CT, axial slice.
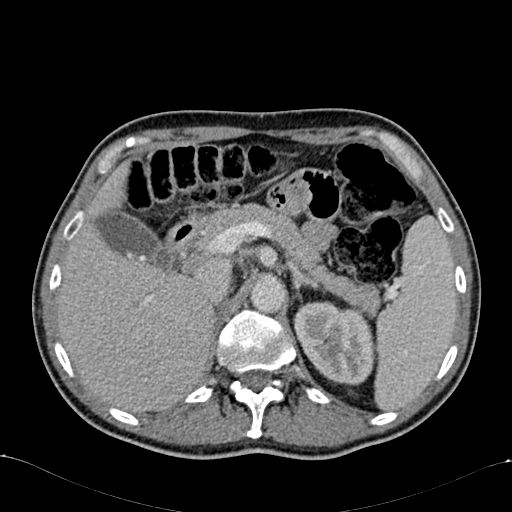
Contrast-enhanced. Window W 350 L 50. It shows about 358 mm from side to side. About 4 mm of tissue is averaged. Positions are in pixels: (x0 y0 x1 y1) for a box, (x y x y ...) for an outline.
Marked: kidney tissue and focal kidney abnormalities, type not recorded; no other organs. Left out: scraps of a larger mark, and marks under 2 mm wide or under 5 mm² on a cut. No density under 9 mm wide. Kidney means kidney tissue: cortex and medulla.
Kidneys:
The right kidney is not seen on this cut. Left kidney tissue: (293 301 375 387); the slice crosses its upper third.
No focal abnormality is marked in the left kidney on this image.